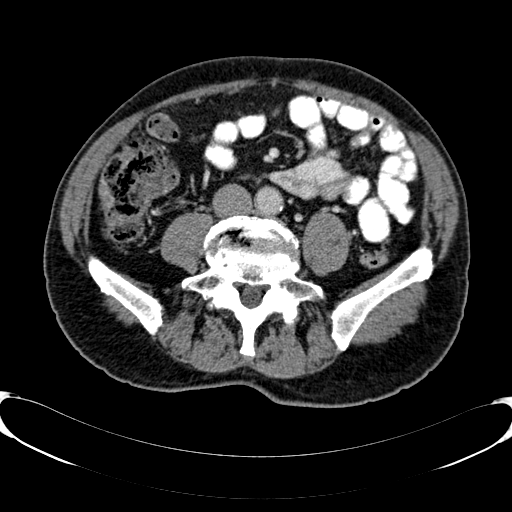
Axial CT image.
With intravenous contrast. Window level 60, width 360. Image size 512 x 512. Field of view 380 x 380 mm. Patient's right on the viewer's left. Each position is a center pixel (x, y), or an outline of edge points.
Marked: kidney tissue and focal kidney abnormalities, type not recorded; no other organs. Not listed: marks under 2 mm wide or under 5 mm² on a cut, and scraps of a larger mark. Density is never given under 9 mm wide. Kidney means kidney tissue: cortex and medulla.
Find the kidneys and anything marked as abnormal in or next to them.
No kidney is on this slice, which lies about 3 cm below the level of the kidneys.